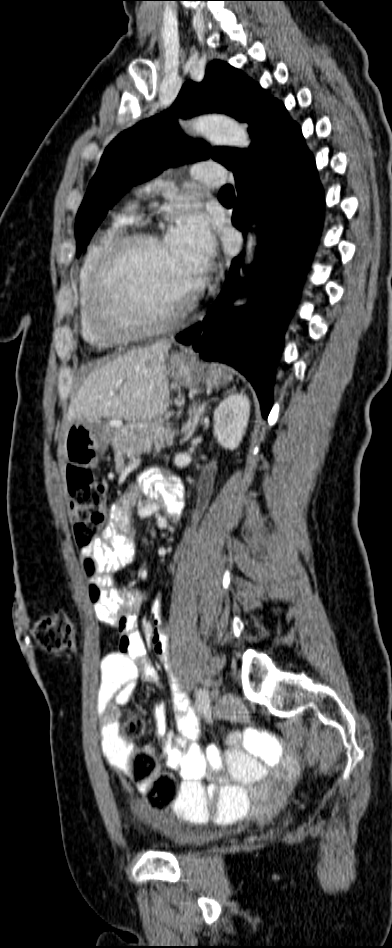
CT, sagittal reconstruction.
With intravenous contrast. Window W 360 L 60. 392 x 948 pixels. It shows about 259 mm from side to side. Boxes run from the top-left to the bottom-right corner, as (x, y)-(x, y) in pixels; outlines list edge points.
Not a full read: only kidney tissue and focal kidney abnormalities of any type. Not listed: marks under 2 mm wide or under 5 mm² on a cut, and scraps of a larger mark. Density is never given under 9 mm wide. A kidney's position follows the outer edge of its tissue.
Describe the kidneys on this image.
The left renal parenchyma is at (211, 393)-(252, 450).
No focal abnormality is recorded in the left kidney on this cut.